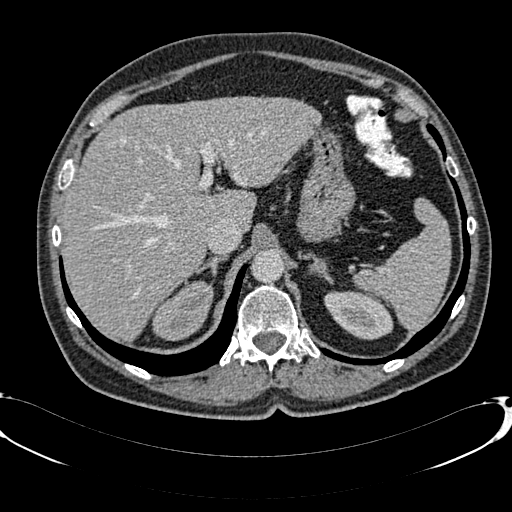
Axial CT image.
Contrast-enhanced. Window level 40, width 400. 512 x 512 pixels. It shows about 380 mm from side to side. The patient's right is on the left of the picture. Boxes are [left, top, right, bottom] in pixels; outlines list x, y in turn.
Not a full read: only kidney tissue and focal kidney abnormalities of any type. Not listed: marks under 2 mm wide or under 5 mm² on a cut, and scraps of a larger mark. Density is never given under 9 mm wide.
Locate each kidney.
Right kidney tissue: outline [197, 282, 201, 282, 209, 286, 212, 290, 212, 302, 210, 304, 210, 311, 207, 311, 205, 318, 199, 329, 191, 336, 181, 340, 166, 339, 157, 335, 153, 329, 153, 318, 160, 306, 183, 288]; the slice crosses its upper third. Left kidney tissue: outline [331, 292, 353, 292, 354, 294, 365, 295, 369, 298, 376, 300, 384, 307, 389, 317, 391, 318, 391, 331, 387, 334, 382, 335, 381, 337, 372, 338, 371, 340, 368, 340, 367, 338, 357, 337, 356, 335, 345, 330, 339, 323, 335, 321, 333, 316, 326, 307, 326, 295, 330, 294]; the slice crosses its upper third.
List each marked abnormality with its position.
No focal lesion is recorded in either kidney on this cut.